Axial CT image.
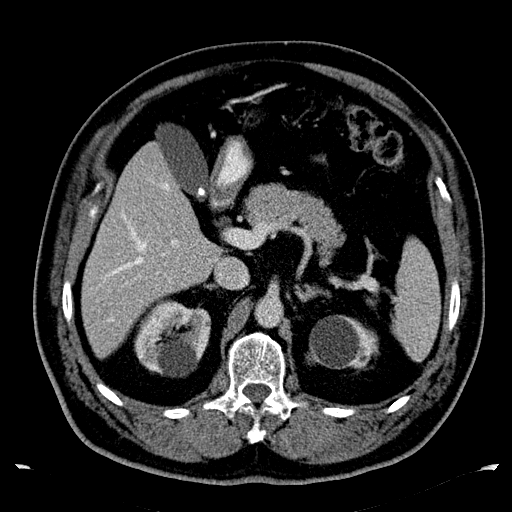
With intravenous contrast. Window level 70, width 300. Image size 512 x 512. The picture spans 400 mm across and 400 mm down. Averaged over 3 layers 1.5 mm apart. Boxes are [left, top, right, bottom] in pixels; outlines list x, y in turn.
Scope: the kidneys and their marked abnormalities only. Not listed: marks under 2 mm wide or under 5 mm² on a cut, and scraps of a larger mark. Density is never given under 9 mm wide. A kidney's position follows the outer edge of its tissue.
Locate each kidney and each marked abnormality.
Right kidney tissue: outline [164, 302, 173, 302, 187, 309, 205, 311, 210, 318, 210, 321, 206, 323, 206, 325, 210, 326, 210, 334, 205, 350, 199, 360, 196, 359, 196, 353, 191, 346, 180, 340, 173, 342, 177, 335, 184, 334, 188, 331, 187, 327, 182, 326, 176, 328, 165, 335, 161, 339, 161, 340, 164, 344, 159, 348, 156, 359, 156, 362, 160, 372, 159, 373, 150, 369, 141, 361, 137, 353, 136, 343, 139, 330, 143, 322, 156, 306], cut through its upper pole. Left kidney tissue: outline [342, 315, 352, 316, 360, 319, 370, 330, 370, 332, 373, 335, 375, 340, 376, 343, 375, 352, 360, 367, 348, 367, 345, 368, 346, 365, 350, 364, 355, 360, 361, 347, 361, 339, 354, 326, 349, 321, 343, 318]; the slice crosses its upper pole.
The right kidney has a lesion of 33 mm, posterior part, outline [177, 340, 184, 341, 194, 348, 196, 352, 198, 366, 194, 372, 184, 378, 169, 378, 162, 376, 156, 363, 158, 349, 165, 343, 174, 342]; about 10 HU inside, close to water in density, hypodense to the adjacent parenchyma (80 HU).
Right renal lesion, at [205, 320, 213, 327]; smaller than 5 mm in this plane.
The left kidney has a lesion of 9 mm, at [306, 351, 316, 363].
The left kidney has a lesion of 42 mm, medial part, outline [337, 315, 345, 318, 354, 325, 361, 338, 361, 348, 355, 361, 351, 364, 341, 368, 331, 368, 324, 365, 316, 358, 310, 345, 310, 333, 312, 328, 314, 328, 317, 325, 318, 320, 324, 317]; average density 5 HU, close to water in density, lower than the kidney tissue beside it (about 85 HU).